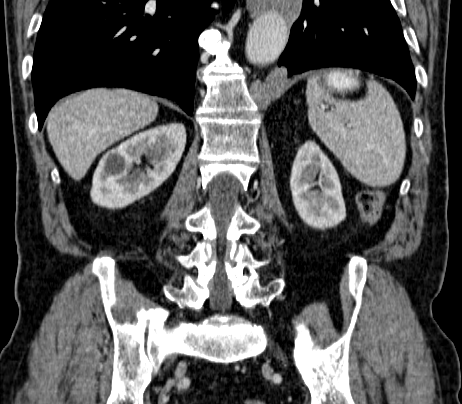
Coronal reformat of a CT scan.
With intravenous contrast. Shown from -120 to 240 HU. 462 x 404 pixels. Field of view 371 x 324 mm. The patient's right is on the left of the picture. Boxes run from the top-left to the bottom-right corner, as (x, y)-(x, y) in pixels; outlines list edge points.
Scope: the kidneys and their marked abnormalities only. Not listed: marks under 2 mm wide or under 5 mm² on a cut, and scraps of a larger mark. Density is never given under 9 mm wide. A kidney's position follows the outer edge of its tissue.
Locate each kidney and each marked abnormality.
Right kidney (88, 121)-(188, 211). The left renal parenchyma is at (288, 138)-(348, 232).
18 x 16 mm lesion of the right kidney, lateral part, at (103, 154)-(126, 175); attenuation near 10 HU, close to water in density.
The left kidney shows no marked lesion here.